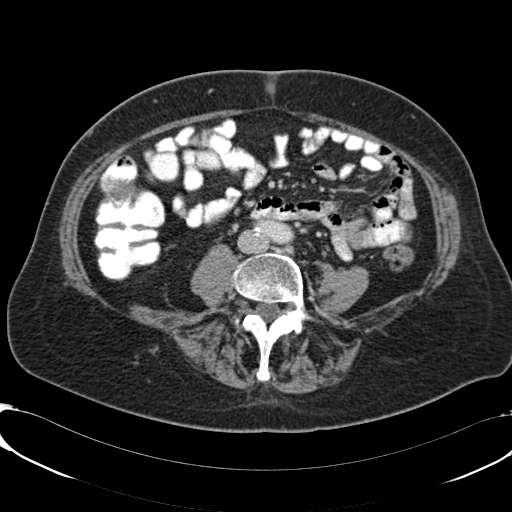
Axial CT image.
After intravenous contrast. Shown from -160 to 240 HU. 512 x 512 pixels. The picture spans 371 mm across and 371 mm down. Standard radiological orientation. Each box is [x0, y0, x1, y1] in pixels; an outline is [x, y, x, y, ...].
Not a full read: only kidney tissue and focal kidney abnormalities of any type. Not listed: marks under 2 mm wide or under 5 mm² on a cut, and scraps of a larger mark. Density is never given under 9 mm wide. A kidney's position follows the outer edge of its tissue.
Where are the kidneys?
This slice is less than 3 cm below the level of the kidneys and shows no kidney.
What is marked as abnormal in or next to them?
None.